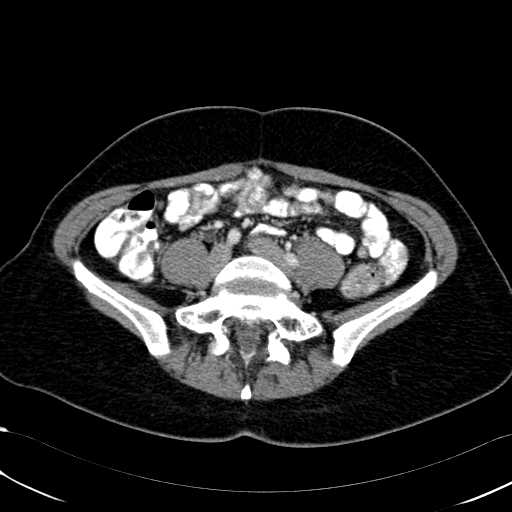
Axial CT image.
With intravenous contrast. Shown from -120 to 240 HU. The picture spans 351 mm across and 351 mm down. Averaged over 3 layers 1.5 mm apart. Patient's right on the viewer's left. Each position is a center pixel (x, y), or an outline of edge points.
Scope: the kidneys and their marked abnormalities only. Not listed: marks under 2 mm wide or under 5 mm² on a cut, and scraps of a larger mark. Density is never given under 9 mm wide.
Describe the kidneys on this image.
No kidney is on this slice, which lies about 5 cm below the level of the kidneys.